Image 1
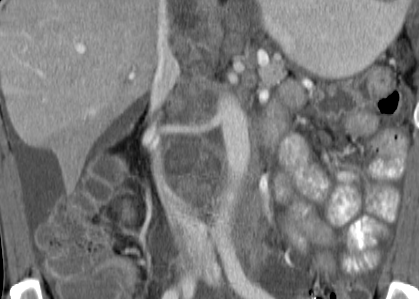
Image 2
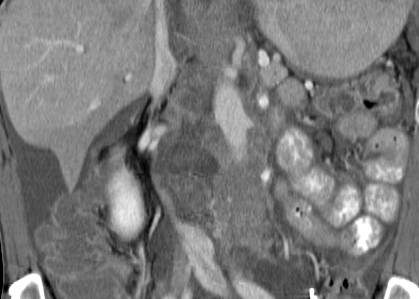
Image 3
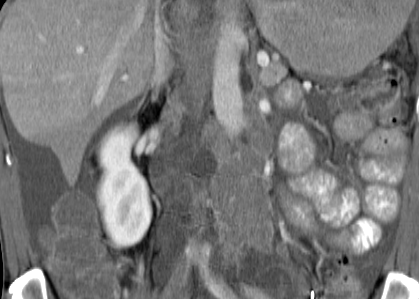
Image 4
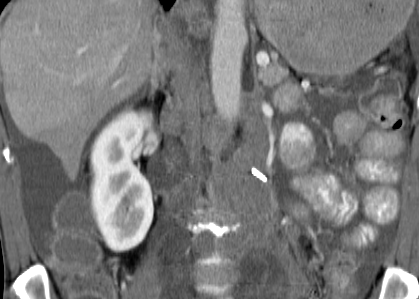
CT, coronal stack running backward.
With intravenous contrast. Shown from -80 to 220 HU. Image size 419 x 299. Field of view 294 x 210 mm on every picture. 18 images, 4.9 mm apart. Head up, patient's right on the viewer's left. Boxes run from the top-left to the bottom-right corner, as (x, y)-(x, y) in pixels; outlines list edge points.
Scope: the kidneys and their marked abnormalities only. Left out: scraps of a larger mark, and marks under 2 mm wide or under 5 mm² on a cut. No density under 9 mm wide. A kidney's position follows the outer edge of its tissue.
Right kidney: first seen on image 2. On image 3, right kidney (97, 125)-(153, 250). Images 1 to 4: no focal lesion recorded.
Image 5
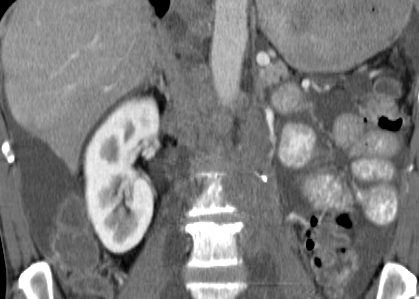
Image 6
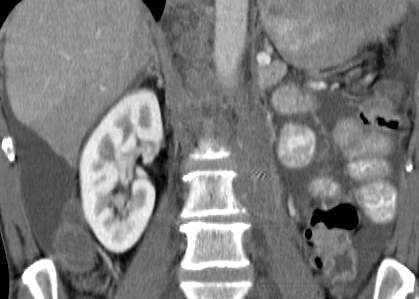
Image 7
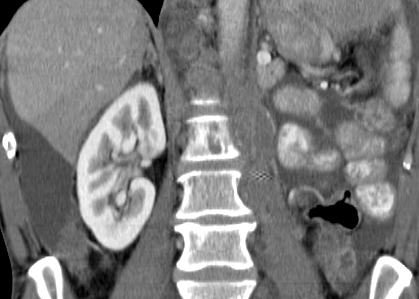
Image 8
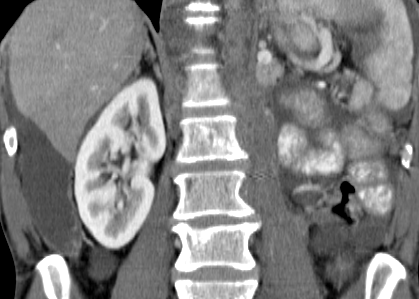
Image 7: right kidney (75, 82)-(167, 254). No focal lesion is marked on images 5 to 8.
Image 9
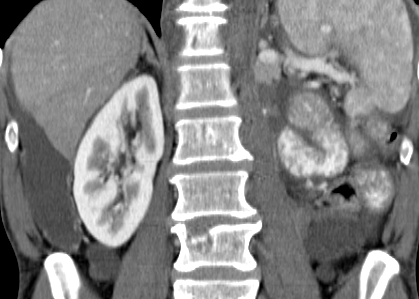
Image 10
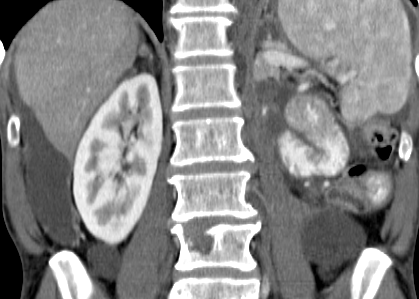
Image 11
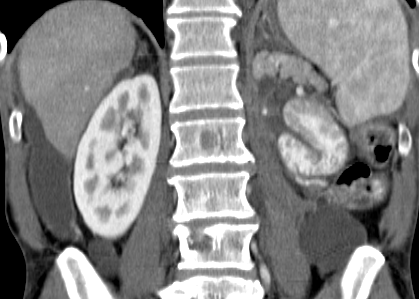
Image 10: right kidney (71, 70)-(165, 247). Images 9 to 11: no focal lesion recorded.
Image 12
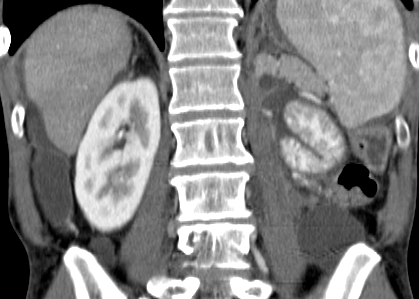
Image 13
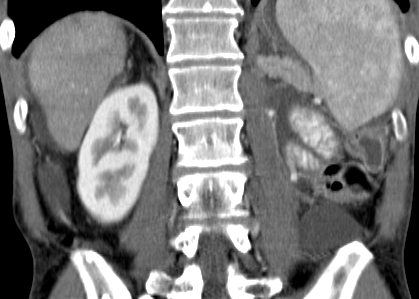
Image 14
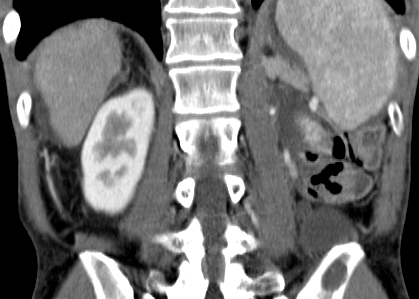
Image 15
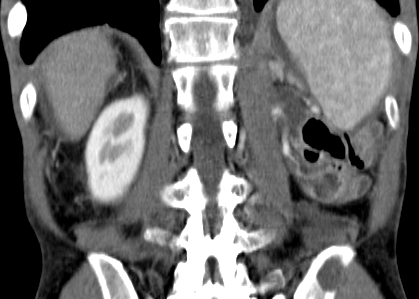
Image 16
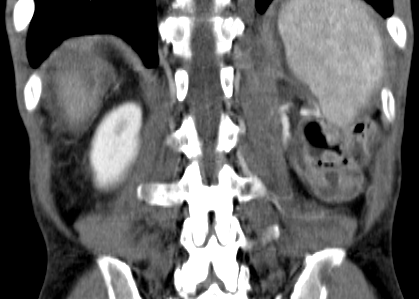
Image 13: right kidney (76, 81)-(160, 225). Images 12 to 16: no focal lesion recorded.
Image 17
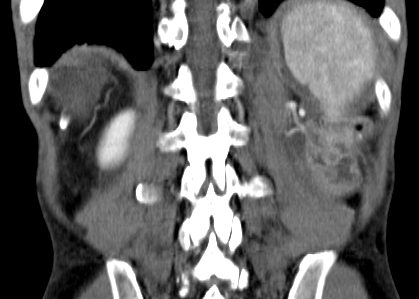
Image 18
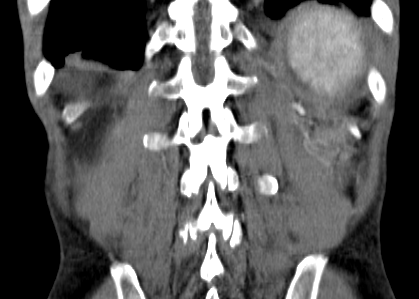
On image 17, right kidney (97, 110)-(134, 168). Images 17 to 18: no focal lesion recorded. Right kidney: last seen on image 17.
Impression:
Right kidney: about 13 cm long, about 270 mL of kidney tissue, no marked focal lesions.
The left kidney is absent.